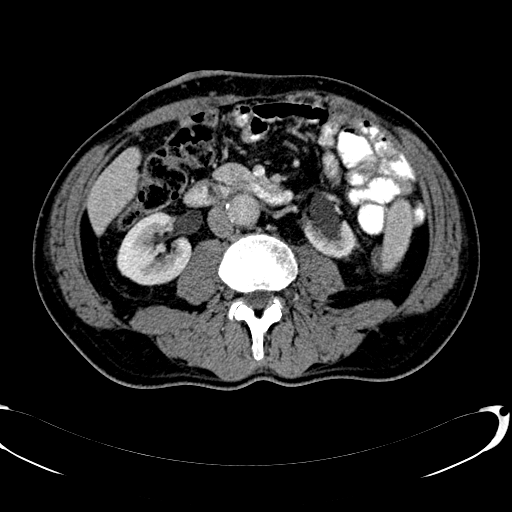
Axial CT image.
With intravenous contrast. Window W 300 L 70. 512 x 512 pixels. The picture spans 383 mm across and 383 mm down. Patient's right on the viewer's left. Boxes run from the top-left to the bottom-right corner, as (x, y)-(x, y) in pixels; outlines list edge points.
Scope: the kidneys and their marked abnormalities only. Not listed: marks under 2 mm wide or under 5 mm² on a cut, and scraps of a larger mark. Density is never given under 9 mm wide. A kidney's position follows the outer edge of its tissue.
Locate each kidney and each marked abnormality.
Right kidney (116, 211)-(193, 287). Left kidney tissue: (300, 216)-(358, 259), at the level of its upper pole.
No focal abnormality is marked in either kidney on this image.